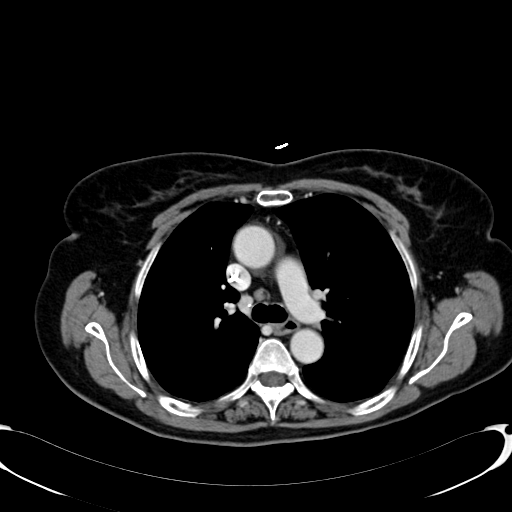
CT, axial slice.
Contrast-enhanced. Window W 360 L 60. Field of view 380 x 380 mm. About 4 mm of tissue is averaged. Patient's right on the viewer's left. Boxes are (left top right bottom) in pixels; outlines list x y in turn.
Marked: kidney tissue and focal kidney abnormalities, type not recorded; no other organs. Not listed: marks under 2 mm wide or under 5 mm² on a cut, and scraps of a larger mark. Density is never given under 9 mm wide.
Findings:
No kidney is on this slice, which lies roughly 17 cm above the level of the kidneys.